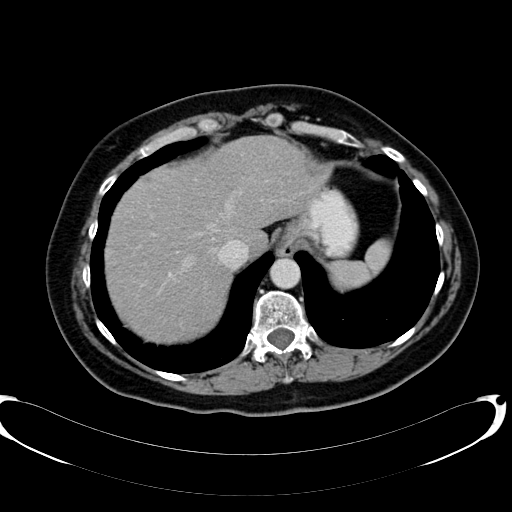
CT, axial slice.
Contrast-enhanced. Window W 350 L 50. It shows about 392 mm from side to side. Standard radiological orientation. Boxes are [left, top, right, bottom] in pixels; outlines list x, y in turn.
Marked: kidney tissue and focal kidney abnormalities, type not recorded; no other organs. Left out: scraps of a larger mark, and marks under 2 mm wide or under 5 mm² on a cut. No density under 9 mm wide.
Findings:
No kidney is on this slice, which lies about 3 cm above the level of the kidneys.